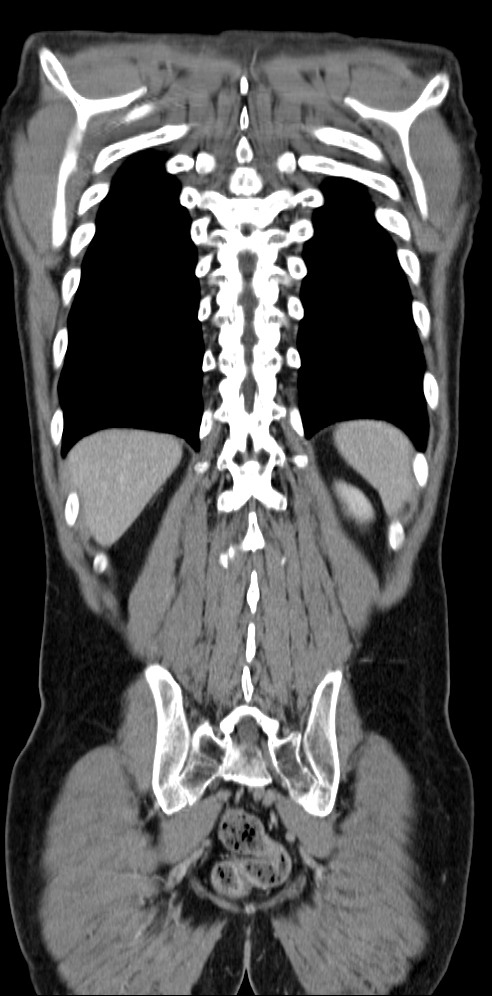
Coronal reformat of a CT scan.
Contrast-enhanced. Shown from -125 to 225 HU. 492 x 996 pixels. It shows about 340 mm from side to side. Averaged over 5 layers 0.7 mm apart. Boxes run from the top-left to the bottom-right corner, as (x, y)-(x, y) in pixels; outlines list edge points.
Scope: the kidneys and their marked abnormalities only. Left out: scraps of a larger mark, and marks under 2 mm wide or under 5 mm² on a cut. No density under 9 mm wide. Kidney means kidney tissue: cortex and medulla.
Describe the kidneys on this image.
No right kidney on this image. Left kidney (334, 480)-(375, 523).
The left kidney shows no marked lesion here.